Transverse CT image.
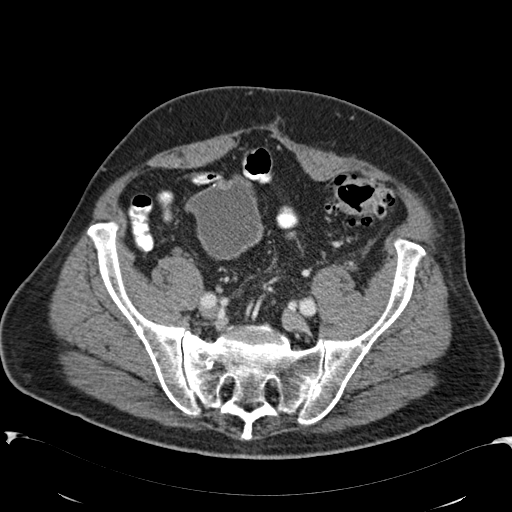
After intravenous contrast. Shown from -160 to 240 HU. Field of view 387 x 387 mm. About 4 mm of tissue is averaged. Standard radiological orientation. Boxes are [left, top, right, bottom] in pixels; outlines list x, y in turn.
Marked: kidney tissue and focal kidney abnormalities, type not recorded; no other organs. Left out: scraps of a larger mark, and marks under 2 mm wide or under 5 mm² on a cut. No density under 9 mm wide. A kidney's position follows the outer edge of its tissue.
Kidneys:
The slice lies below the level of the kidneys, by about 9 cm; no kidney tissue is cut.